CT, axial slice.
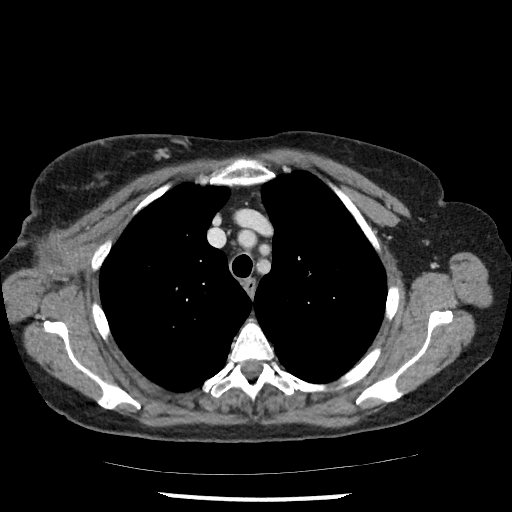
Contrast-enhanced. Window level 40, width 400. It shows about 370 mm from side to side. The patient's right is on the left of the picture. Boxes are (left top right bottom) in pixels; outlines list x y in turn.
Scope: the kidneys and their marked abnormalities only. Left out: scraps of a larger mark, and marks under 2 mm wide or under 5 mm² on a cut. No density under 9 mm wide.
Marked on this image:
No kidney is on this slice, which lies about 22 cm above the level of the kidneys.